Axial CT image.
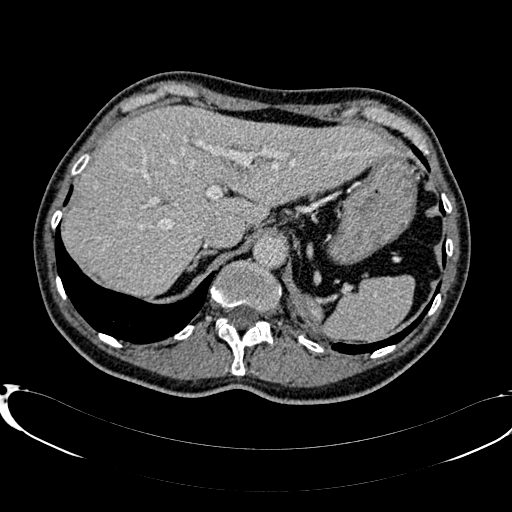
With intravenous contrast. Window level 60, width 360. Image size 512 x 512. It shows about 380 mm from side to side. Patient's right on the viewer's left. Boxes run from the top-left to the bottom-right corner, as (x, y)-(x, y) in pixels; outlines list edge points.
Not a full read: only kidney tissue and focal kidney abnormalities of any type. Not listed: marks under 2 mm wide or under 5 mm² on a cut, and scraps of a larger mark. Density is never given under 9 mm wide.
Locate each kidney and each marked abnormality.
This slice is roughly 4 cm above the level of the kidney and shows no kidney.